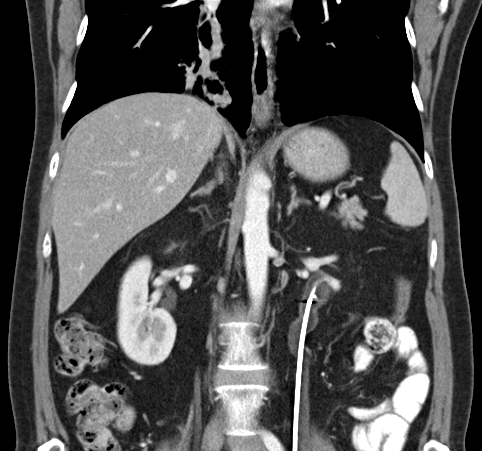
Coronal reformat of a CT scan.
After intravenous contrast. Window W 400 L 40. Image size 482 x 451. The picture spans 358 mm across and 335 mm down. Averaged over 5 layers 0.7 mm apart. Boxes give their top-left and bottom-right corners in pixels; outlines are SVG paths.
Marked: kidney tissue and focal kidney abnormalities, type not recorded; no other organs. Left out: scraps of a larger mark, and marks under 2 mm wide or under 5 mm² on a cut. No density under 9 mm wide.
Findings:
The right renal parenchyma is at x1=116 y1=257 x2=178 y2=367. No left kidney on this image.
The right kidney shows no marked abnormality here.